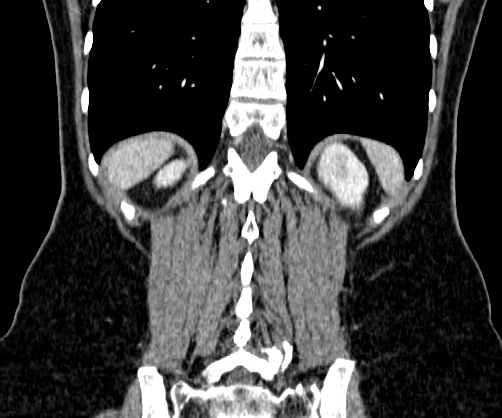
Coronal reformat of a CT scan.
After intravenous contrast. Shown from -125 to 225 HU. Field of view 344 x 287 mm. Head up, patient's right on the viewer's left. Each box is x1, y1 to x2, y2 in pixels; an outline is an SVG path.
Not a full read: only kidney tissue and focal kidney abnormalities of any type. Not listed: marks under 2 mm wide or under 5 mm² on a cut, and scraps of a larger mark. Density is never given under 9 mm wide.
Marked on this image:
The right renal parenchyma is at x1=153 y1=160 x2=191 y2=188. Left kidney tissue: x1=315 y1=140 x2=370 y2=212.
No focal abnormality is marked in the right kidney on this image.